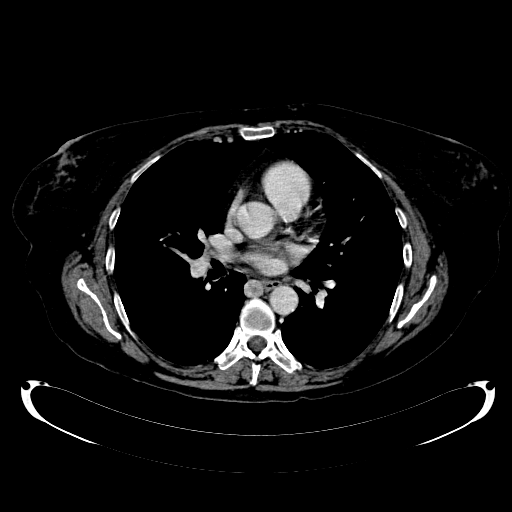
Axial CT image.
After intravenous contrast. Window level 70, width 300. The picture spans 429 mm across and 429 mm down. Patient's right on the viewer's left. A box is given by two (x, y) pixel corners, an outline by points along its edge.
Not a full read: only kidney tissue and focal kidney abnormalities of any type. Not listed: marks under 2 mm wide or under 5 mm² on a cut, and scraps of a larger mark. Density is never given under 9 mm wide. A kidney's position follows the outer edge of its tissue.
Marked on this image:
This slice is roughly 12 cm above the level of the kidney and shows no kidney.